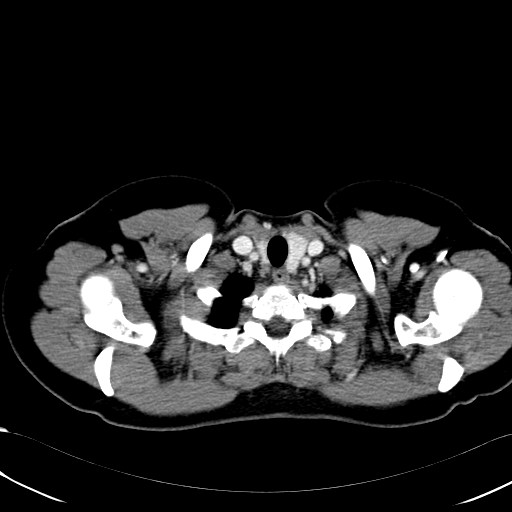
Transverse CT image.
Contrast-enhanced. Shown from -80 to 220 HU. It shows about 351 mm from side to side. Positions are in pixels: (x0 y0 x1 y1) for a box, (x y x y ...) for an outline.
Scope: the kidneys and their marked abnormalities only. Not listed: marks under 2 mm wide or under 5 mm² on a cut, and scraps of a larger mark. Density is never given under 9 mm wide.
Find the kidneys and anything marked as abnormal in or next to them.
This slice is roughly 23 cm above the level of the kidneys and shows no kidney.